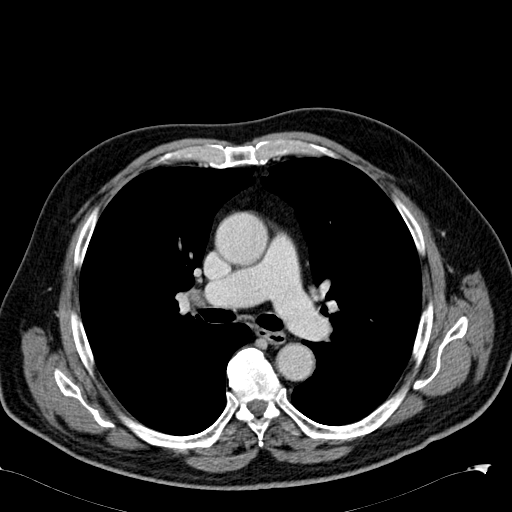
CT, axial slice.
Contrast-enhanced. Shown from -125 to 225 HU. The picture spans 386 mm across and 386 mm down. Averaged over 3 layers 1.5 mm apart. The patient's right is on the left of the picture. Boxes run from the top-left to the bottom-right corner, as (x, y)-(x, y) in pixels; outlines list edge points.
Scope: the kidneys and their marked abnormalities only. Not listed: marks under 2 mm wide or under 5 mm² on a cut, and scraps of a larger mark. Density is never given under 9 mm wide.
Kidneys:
This slice is roughly 19 cm above the level of the kidney and shows no kidney.